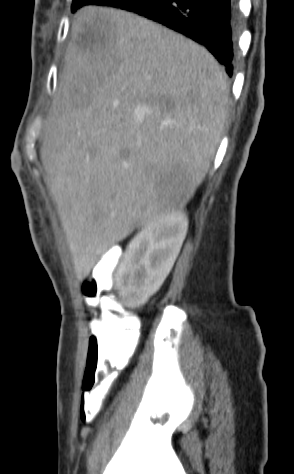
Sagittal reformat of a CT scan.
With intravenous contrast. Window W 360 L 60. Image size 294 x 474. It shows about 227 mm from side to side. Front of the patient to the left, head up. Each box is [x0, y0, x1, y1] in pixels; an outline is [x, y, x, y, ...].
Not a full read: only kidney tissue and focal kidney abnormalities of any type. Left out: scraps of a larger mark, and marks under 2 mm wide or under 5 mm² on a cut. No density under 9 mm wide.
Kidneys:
Right kidney [114, 210, 191, 310].
The right kidney shows no marked focal lesion here.